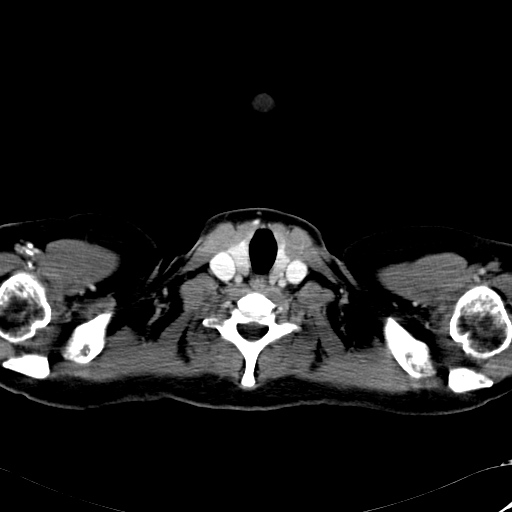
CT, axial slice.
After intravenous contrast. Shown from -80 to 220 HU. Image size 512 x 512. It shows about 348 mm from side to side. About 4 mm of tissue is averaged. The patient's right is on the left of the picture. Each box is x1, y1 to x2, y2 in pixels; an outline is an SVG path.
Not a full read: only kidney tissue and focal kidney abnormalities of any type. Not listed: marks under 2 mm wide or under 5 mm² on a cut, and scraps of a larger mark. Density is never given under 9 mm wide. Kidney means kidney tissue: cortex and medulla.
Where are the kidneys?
This slice is roughly 27 cm above the level of the kidneys and shows no kidney.
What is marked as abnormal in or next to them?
None.